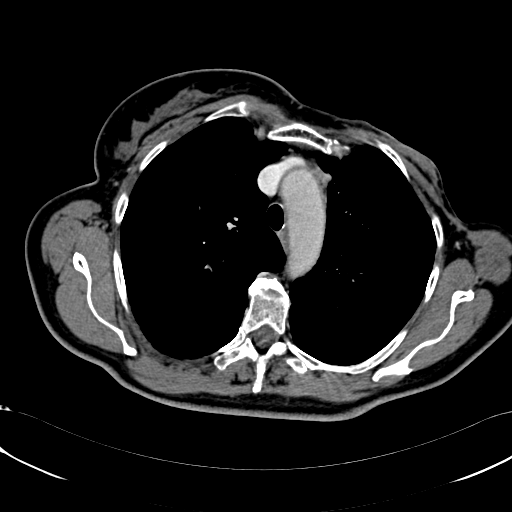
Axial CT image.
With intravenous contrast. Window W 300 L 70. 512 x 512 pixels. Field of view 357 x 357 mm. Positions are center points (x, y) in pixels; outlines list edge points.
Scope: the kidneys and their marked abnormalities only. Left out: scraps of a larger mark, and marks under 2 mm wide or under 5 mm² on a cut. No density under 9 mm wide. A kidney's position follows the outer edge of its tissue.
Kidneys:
This slice is about 22 cm above the level of the kidneys and shows no kidney.